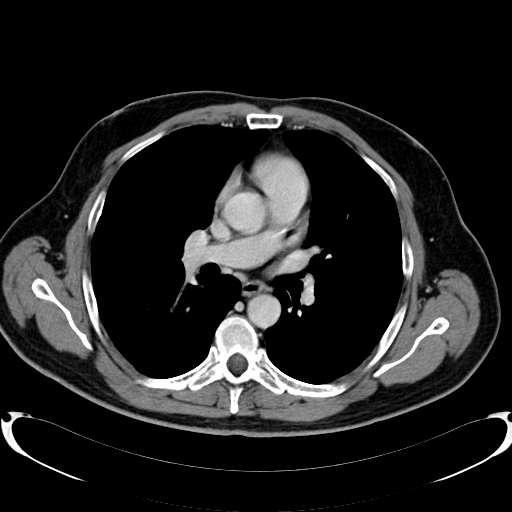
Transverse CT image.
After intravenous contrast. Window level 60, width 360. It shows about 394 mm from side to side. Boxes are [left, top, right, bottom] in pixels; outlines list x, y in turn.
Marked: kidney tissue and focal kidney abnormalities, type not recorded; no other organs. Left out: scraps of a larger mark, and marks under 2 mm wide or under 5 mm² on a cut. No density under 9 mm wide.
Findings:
No kidney is on this slice, which lies roughly 14 cm above the level of the kidneys.